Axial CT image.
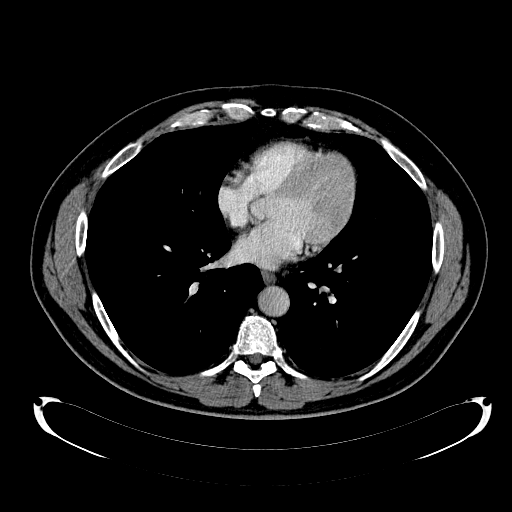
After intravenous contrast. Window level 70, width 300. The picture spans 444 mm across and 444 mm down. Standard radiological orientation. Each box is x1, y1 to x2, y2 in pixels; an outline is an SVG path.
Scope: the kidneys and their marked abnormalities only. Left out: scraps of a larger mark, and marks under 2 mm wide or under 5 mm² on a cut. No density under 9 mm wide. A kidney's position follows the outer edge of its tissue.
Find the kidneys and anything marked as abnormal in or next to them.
This slice is about 12 cm above the level of the kidneys and shows no kidney.